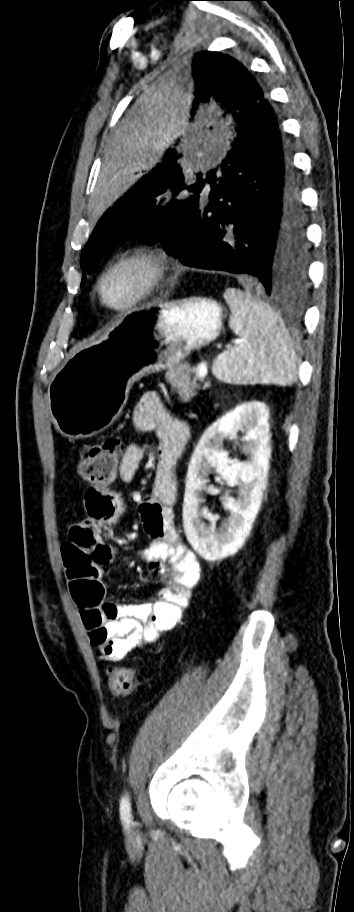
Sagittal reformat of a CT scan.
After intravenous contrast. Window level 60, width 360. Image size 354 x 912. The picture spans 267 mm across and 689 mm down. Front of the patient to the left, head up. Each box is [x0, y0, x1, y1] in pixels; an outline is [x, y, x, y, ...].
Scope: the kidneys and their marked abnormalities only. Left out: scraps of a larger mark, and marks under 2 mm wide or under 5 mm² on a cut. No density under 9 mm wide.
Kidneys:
Left kidney tissue: outline [250, 401, 258, 401, 264, 403, 269, 410, 269, 430, 270, 440, 272, 443, 272, 451, 269, 460, 267, 484, 261, 500, 259, 511, 251, 531, 239, 550, 234, 555, 229, 556, 221, 561, 206, 562, 190, 546, 183, 528, 183, 498, 185, 495, 186, 476, 190, 459, 196, 444, 203, 433, 211, 424, 227, 413, 229, 413, 240, 404].
No focal abnormality is marked in the left kidney on this image.